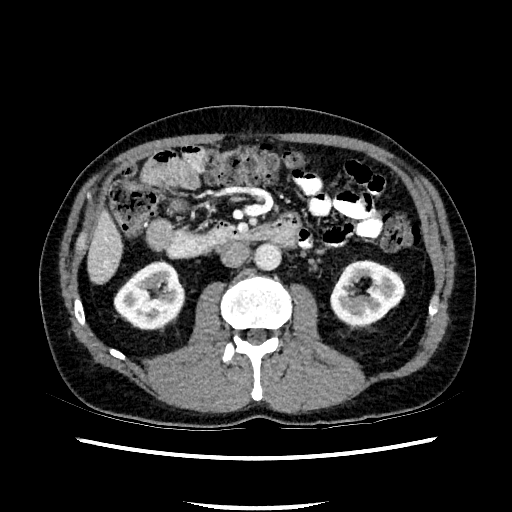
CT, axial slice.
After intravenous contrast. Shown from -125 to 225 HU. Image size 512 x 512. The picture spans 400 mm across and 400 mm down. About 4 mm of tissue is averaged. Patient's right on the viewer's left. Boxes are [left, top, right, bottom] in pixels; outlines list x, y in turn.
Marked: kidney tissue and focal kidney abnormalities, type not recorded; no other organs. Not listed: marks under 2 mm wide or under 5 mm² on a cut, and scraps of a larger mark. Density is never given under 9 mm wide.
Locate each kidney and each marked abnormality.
Right kidney [113, 260, 186, 331]. The left renal parenchyma is at [330, 258, 406, 328].
No focal abnormality is recorded in either kidney on this cut.